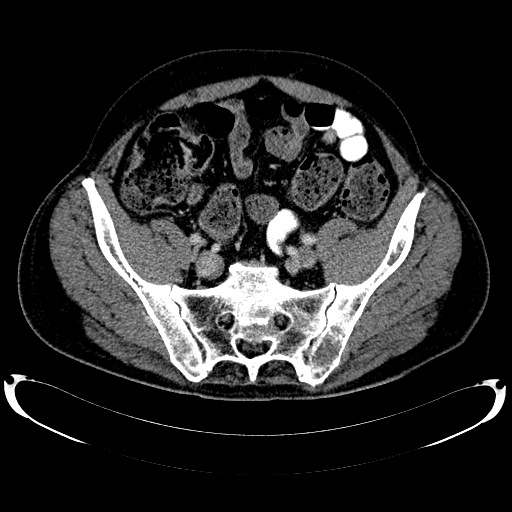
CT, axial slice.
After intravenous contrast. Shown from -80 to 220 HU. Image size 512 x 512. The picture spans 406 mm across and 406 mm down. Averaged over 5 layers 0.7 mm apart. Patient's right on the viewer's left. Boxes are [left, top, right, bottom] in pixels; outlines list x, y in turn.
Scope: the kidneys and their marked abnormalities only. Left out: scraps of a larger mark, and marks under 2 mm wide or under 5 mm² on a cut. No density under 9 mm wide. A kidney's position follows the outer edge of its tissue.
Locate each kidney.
The slice lies below the level of the kidneys, by roughly 9 cm; no kidney tissue is cut.
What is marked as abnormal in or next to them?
None.